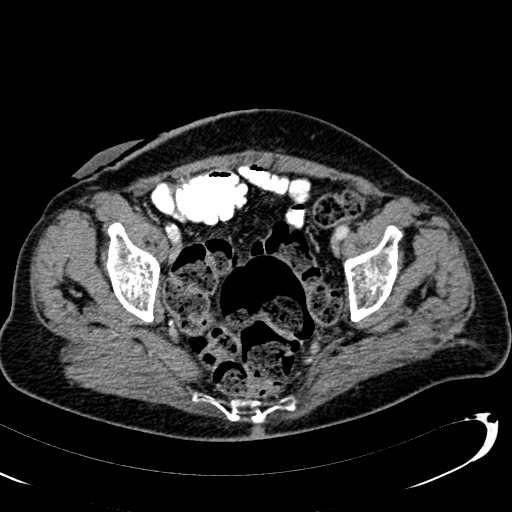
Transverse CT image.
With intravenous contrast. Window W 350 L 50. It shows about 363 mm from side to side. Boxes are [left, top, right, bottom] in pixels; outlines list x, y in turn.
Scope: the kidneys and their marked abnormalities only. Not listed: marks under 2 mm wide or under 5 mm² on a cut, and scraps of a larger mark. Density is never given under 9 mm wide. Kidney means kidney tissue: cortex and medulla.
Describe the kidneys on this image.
No kidney is on this slice, which lies about 10 cm below the level of the kidneys.